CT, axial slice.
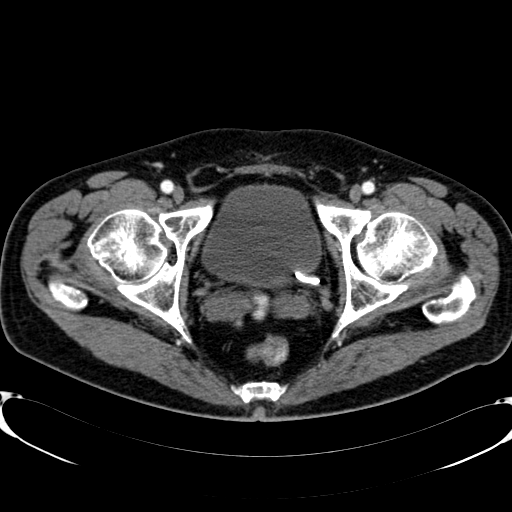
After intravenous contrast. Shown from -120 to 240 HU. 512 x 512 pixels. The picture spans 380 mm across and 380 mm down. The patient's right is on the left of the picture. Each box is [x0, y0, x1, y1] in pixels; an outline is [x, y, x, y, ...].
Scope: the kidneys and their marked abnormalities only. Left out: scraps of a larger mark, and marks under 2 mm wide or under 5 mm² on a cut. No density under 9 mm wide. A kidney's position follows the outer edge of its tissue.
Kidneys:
No kidney is on this slice, which lies about 19 cm below the level of the kidneys.